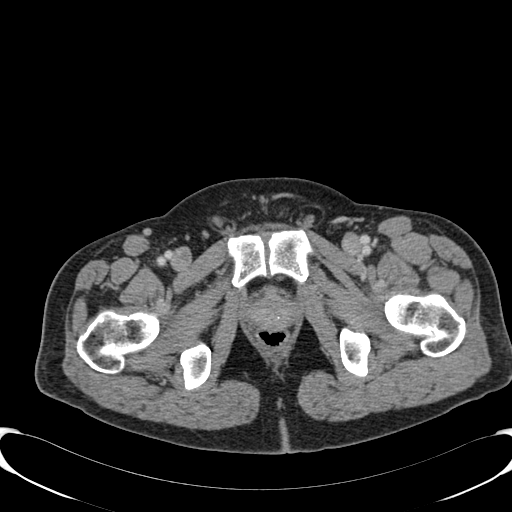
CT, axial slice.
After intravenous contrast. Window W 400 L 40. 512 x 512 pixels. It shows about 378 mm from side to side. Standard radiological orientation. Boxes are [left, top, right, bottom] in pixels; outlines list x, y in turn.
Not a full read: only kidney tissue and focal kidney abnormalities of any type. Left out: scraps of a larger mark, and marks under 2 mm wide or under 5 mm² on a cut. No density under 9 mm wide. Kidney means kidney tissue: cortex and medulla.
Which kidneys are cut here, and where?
This slice is roughly 17 cm below the level of the kidney and shows no kidney.
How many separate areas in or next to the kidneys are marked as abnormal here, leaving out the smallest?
None.